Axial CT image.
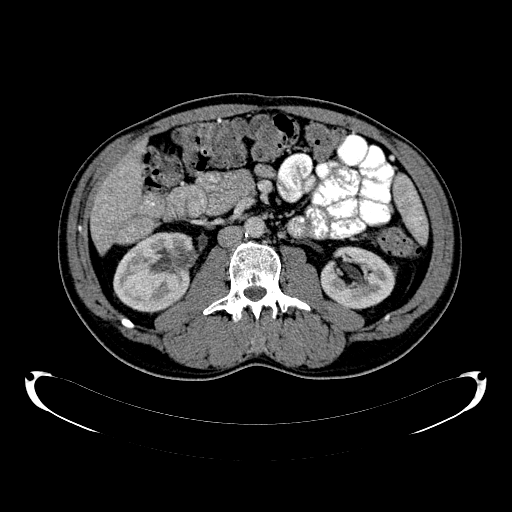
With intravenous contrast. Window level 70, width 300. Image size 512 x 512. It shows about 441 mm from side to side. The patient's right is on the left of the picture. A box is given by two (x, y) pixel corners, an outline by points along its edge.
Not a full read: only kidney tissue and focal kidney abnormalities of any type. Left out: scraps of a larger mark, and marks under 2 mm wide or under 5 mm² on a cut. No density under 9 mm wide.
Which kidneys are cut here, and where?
Right kidney tissue: outline (158, 233) (180, 233) (187, 236) (191, 240) (196, 252) (195, 261) (188, 272) (188, 286) (186, 291) (178, 301) (171, 306) (161, 310) (138, 310) (130, 307) (119, 298) (114, 291) (113, 280) (117, 268) (125, 255) (143, 240). Left kidney tissue: outline (346, 246) (360, 247) (364, 250) (373, 252) (385, 262) (387, 262) (392, 269) (392, 272) (395, 275) (395, 286) (390, 295) (386, 297) (382, 302) (368, 308) (351, 309) (332, 300) (325, 293) (322, 286) (322, 271) (323, 268) (330, 261) (334, 261) (334, 267) (336, 268) (340, 278) (348, 283) (350, 286) (354, 287) (366, 282) (366, 275) (368, 275) (368, 270) (366, 268) (355, 264) (350, 258) (345, 256) (341, 258) (333, 258) (334, 251) (340, 247).
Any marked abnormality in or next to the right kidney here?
None to list on this cut.
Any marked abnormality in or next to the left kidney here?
No. No focal lesion is recorded in the left kidney on this cut.